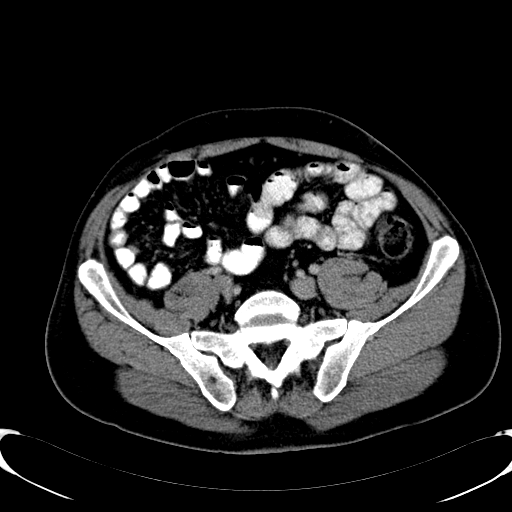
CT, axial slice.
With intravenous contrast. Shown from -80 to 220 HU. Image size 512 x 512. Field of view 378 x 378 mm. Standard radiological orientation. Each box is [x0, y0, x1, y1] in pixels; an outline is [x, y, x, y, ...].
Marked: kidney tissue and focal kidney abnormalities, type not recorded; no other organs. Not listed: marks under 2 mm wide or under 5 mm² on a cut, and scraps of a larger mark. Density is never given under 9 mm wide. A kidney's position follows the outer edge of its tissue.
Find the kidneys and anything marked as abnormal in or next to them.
This slice is about 5 cm below the level of the kidney and shows no kidney.